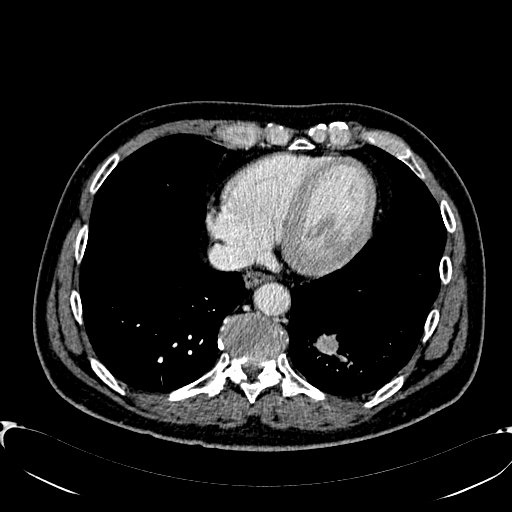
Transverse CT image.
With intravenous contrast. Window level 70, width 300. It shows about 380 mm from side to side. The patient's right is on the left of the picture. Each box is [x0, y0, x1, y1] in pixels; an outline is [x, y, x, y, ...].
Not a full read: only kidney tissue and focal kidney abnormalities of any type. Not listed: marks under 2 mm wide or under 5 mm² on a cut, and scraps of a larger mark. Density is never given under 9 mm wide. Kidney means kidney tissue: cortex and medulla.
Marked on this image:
This slice is roughly 6 cm above the level of the kidney and shows no kidney.